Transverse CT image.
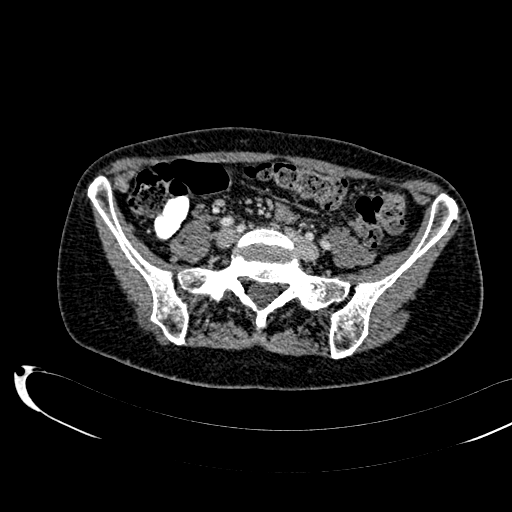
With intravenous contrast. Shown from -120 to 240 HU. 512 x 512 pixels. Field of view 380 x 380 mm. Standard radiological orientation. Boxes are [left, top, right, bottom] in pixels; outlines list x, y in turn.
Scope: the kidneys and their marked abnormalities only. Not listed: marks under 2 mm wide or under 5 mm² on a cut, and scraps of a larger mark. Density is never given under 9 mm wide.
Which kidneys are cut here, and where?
No kidney is on this slice, which lies roughly 8 cm below the level of the kidneys.
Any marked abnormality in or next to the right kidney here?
No.
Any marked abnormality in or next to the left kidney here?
No.